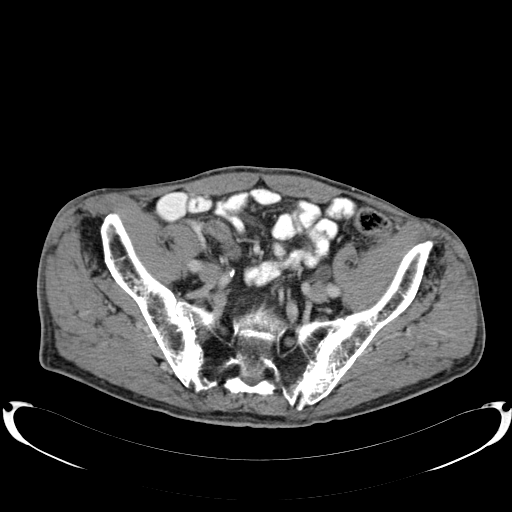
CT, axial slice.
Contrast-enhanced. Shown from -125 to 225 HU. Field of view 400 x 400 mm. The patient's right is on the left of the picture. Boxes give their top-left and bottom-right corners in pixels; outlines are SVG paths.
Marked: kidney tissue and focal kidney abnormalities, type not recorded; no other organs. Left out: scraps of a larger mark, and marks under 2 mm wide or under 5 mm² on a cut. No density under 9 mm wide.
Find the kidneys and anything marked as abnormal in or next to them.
No kidney is on this slice, which lies about 8 cm below the level of the kidneys.